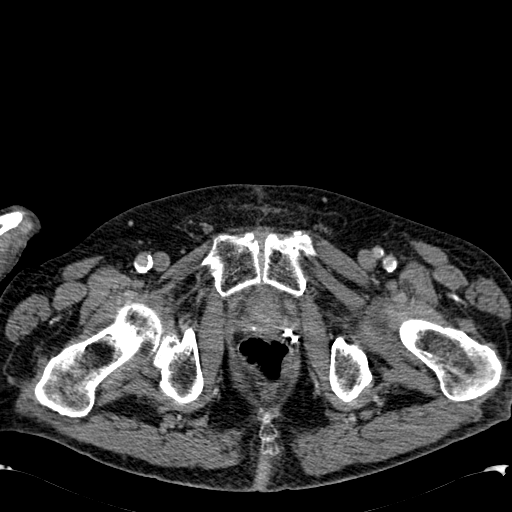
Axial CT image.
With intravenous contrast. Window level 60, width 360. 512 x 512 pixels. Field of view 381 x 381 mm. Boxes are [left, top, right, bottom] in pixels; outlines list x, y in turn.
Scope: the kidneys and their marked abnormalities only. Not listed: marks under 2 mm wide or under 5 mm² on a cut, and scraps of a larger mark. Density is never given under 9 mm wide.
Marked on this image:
No kidney is on this slice, which lies roughly 21 cm below the level of the kidneys.